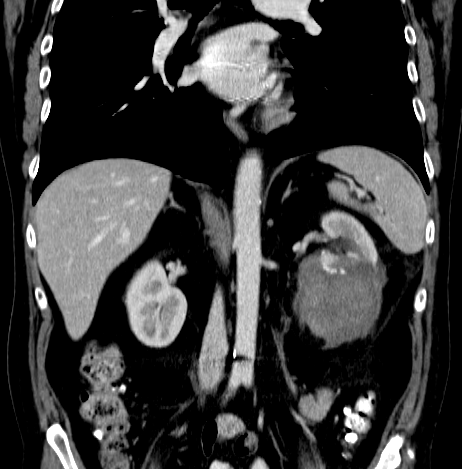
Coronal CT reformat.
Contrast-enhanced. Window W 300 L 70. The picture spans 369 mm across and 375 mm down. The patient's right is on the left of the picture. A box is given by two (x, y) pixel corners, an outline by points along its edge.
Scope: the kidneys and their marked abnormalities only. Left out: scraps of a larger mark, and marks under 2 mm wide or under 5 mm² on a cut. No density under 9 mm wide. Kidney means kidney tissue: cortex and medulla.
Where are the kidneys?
Right kidney (124, 259)-(189, 350). Left kidney tissue: outline (332, 213) (346, 214) (358, 220) (361, 223) (366, 229) (375, 246) (381, 265) (375, 265) (368, 257) (365, 257) (362, 254) (359, 257) (350, 257) (342, 253) (338, 254) (338, 252) (336, 250) (335, 252) (337, 255) (334, 256) (339, 258) (330, 266) (338, 269) (339, 272) (327, 272) (324, 270) (320, 265) (322, 262) (316, 259) (320, 256) (318, 252) (323, 251) (326, 248) (336, 247) (340, 245) (338, 244) (330, 244) (329, 239) (323, 229) (322, 220) (327, 215).
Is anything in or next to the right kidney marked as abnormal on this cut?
Yes. Right renal focal lesion, at (121, 294)-(128, 302); smaller than 5 mm in this plane.
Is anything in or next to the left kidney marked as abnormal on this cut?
Yes. The left kidney has a focal lesion of 8.0 x 7.2 cm, outline (342, 253) (351, 257) (358, 257) (360, 254) (363, 254) (366, 257) (369, 257) (372, 261) (374, 261) (375, 264) (382, 266) (382, 290) (380, 310) (376, 322) (371, 327) (371, 330) (369, 332) (364, 333) (363, 336) (354, 340) (348, 340) (337, 347) (324, 347) (327, 343) (322, 338) (310, 332) (295, 310) (295, 297) (299, 286) (299, 269) (305, 261) (310, 259) (318, 259) (322, 261) (319, 264) (328, 272) (341, 272) (341, 271) (329, 266) (339, 258) (338, 257) (334, 257); about 50 HU inside, darker than the nearby kidney tissue (about 95 HU).